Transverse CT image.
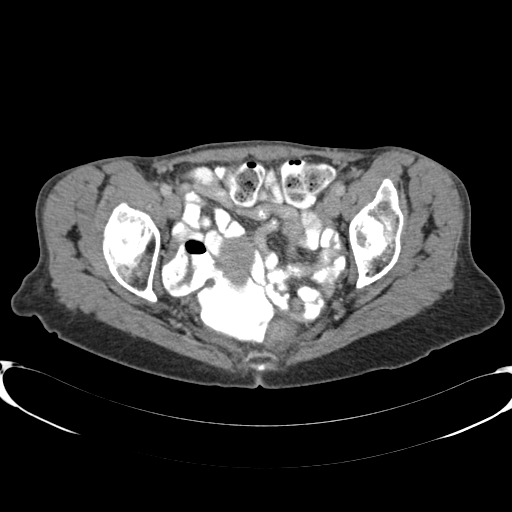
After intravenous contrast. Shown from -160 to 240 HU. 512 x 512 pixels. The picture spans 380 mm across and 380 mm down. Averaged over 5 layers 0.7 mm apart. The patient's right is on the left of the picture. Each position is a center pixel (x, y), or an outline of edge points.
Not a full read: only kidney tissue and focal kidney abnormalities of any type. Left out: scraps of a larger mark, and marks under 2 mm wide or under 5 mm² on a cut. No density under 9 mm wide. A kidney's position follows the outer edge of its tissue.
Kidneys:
This slice is about 12 cm below the level of the kidneys and shows no kidney.